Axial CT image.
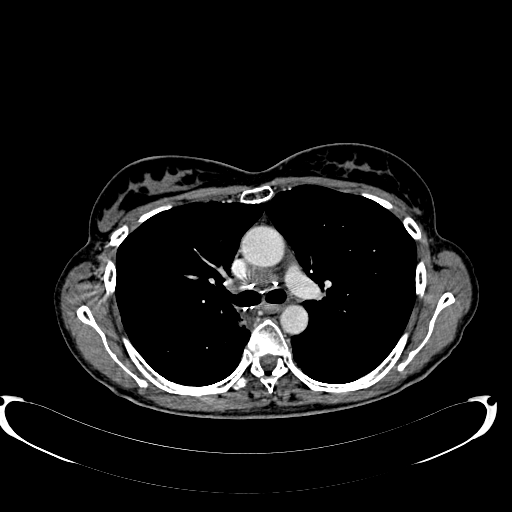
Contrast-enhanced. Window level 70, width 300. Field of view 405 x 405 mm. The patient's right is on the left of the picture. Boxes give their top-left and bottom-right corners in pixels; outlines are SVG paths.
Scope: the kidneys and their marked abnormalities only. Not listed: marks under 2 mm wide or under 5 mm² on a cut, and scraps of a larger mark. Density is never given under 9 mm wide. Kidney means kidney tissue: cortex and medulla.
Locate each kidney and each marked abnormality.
No kidney is on this slice, which lies about 17 cm above the level of the kidney.